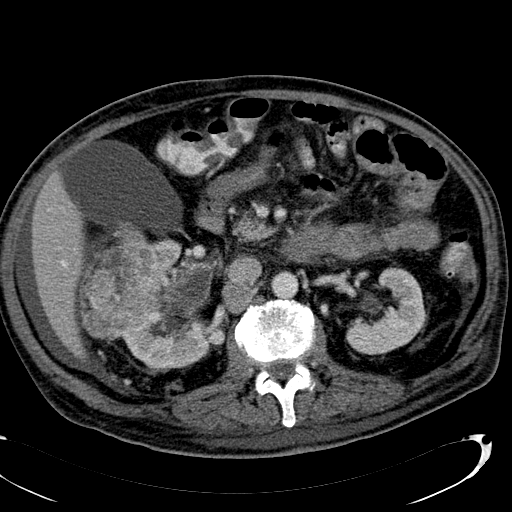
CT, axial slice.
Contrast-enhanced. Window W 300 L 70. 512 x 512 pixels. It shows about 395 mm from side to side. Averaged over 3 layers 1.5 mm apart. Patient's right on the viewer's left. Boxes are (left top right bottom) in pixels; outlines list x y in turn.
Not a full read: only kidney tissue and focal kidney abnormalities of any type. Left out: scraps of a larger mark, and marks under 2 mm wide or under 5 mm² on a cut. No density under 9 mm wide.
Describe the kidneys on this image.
Right kidney tissue: in two parts, outline (161 300 162 305 159 313 159 320 152 328 152 332 155 336 161 336 166 340 177 341 184 334 196 328 204 334 206 340 209 342 209 351 207 352 207 354 203 356 198 362 195 362 191 366 173 369 146 369 152 367 145 364 142 360 137 359 132 354 130 348 127 345 127 338 125 334 143 326 156 310) and outline (149 240 156 242 174 241 178 242 181 246 181 251 178 259 172 264 171 268 166 272 166 276 167 279 169 280 167 285 165 284 161 286 161 268 160 264 156 254 146 245 146 243 150 242). Left kidney tissue: (344 266 427 357); the slice crosses its interpolar region.
Focal abnormality of the right kidney, 92 mm, outline (124 222 138 225 141 228 145 243 156 253 158 257 161 267 161 297 156 311 147 323 141 328 119 337 96 338 87 333 83 328 81 312 78 307 80 300 80 290 83 278 87 270 98 254 113 243 115 229 119 224); about 65 HU inside, darker than the nearby kidney tissue (about 90 HU).
No focal abnormality is marked in the left kidney on this image.